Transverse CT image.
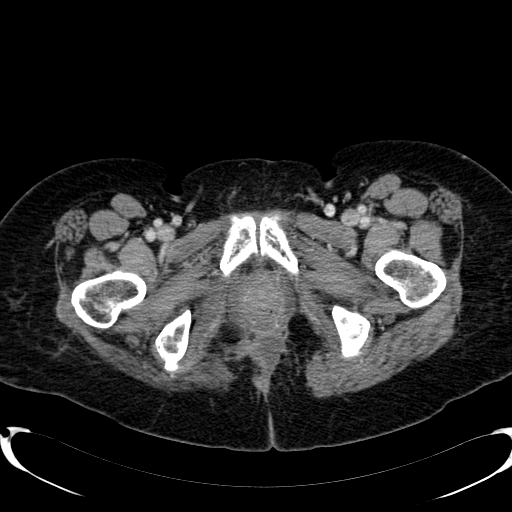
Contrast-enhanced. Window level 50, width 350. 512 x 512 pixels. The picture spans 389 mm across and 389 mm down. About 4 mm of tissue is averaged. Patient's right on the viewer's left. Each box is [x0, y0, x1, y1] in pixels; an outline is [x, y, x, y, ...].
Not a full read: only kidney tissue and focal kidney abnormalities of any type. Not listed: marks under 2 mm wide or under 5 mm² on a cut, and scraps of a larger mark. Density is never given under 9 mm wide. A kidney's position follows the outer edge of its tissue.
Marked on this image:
No kidney is on this slice, which lies about 21 cm below the level of the kidneys.